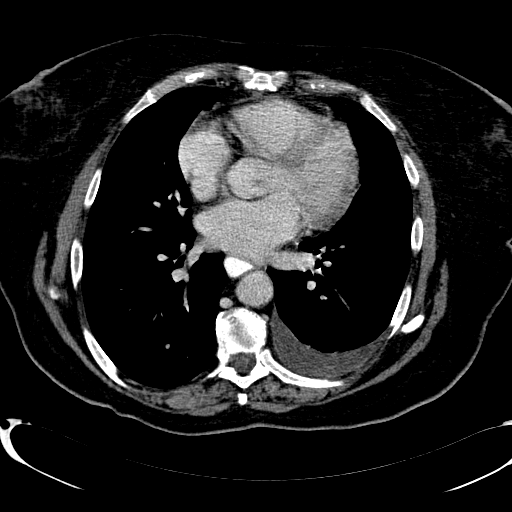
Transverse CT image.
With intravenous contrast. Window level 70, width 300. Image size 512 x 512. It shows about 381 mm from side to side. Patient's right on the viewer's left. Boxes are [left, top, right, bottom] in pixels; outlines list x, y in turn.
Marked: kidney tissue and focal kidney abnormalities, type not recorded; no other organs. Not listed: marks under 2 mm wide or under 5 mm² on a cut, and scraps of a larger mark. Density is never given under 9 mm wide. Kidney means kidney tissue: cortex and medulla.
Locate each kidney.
No kidney is on this slice, which lies about 10 cm above the level of the kidneys.
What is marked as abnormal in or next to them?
None.